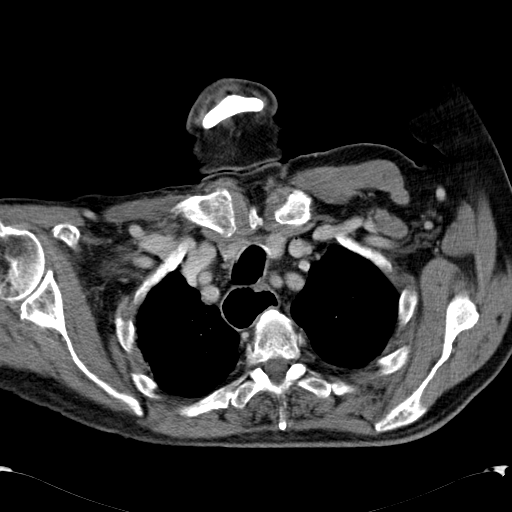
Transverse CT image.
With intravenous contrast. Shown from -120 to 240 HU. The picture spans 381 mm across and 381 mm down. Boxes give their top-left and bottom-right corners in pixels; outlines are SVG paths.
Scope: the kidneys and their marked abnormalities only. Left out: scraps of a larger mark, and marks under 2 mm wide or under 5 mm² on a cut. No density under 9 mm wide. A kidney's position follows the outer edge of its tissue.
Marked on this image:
This slice is roughly 23 cm above the level of the kidneys and shows no kidney.